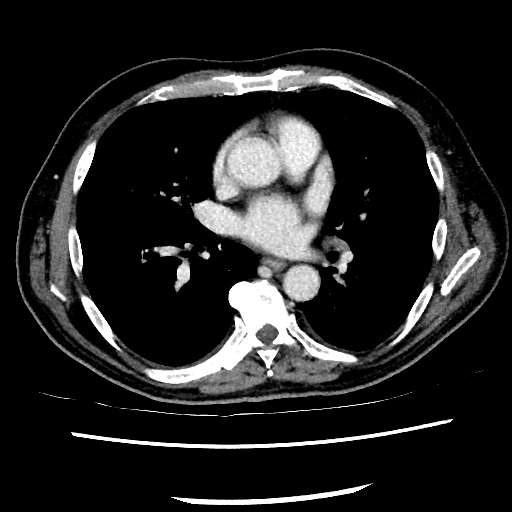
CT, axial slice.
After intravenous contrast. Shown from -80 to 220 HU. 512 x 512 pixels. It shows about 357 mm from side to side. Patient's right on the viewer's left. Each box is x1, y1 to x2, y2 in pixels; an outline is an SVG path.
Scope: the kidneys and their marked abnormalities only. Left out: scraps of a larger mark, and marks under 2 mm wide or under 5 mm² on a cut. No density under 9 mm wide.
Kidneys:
The slice lies above the level of the kidneys, by roughly 12 cm; no kidney tissue is cut.